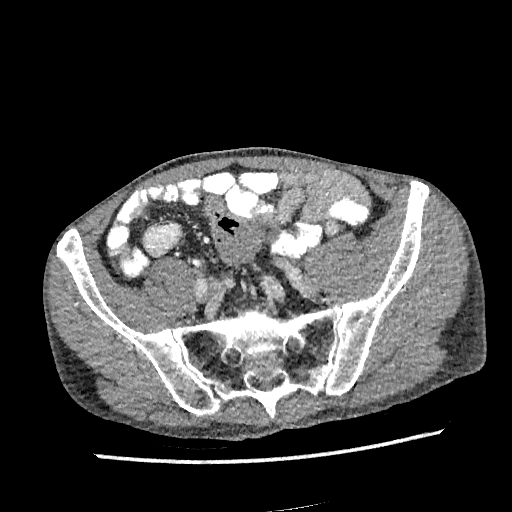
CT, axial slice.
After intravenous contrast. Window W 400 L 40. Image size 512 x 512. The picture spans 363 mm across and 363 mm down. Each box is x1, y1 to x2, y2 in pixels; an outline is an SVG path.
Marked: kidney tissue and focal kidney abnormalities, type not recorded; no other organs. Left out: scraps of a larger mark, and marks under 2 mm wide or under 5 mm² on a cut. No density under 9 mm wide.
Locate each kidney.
This slice is roughly 6 cm below the level of the kidneys and shows no kidney.
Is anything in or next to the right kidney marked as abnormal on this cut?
No.
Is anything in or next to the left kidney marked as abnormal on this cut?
No.